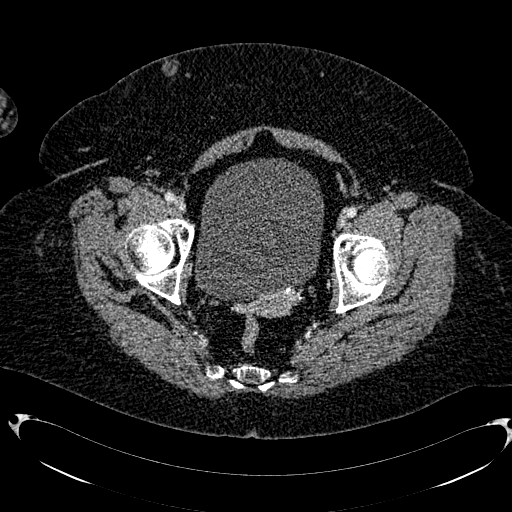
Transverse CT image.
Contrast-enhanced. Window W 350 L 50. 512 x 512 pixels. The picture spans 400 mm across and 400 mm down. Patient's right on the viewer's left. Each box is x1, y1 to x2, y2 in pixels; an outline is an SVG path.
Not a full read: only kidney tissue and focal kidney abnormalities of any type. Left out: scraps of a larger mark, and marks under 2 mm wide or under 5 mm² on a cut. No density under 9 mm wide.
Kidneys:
This slice is about 12 cm below the level of the kidneys and shows no kidney.